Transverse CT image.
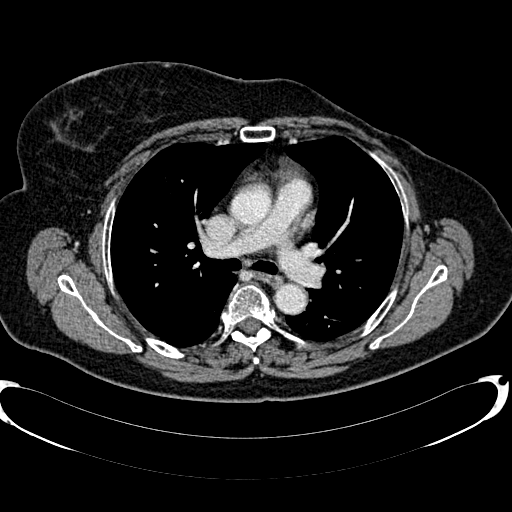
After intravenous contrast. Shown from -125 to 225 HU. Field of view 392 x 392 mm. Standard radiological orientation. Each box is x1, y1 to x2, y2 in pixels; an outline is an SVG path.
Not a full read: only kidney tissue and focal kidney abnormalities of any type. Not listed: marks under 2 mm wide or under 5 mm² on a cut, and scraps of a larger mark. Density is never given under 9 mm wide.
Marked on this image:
No kidney is on this slice, which lies roughly 14 cm above the level of the kidneys.